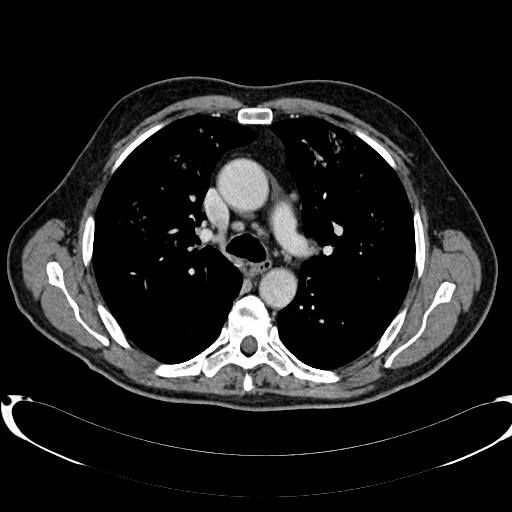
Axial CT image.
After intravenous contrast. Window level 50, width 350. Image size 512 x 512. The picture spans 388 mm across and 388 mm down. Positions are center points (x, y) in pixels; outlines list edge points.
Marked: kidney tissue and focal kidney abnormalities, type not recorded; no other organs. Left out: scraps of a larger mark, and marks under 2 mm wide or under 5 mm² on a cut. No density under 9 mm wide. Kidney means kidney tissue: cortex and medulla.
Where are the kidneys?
No kidney is on this slice, which lies about 20 cm above the level of the kidneys.
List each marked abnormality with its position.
None.